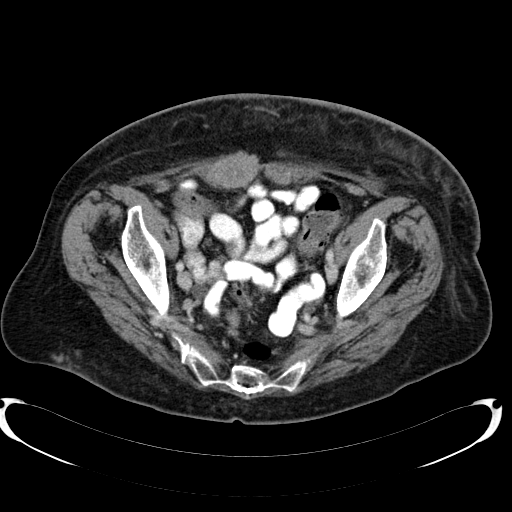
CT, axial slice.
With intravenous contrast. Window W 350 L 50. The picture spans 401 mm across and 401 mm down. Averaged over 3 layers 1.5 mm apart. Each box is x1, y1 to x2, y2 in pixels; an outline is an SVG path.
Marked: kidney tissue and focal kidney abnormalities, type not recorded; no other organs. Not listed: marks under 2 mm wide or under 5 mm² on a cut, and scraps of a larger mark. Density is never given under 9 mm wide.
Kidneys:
This slice is about 9 cm below the level of the kidneys and shows no kidney.